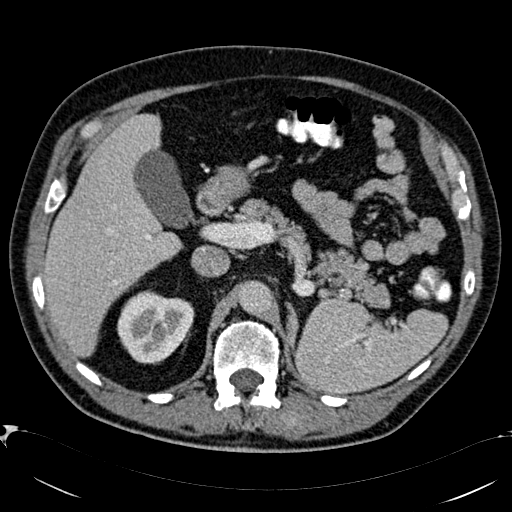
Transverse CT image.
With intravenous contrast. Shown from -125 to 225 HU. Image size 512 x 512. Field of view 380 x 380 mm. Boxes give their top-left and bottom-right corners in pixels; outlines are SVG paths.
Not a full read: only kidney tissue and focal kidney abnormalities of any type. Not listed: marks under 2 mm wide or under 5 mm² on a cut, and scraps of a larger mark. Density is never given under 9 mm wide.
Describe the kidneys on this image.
Right kidney x1=117 y1=289 x2=196 y2=365, at the level of its upper pole. The left kidney is not seen on this cut.
The right kidney shows no marked abnormality here.